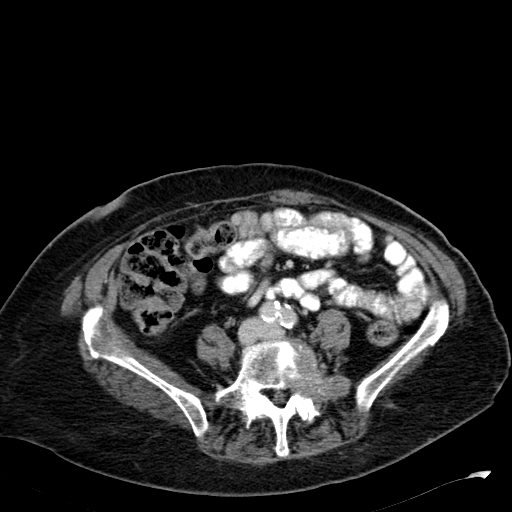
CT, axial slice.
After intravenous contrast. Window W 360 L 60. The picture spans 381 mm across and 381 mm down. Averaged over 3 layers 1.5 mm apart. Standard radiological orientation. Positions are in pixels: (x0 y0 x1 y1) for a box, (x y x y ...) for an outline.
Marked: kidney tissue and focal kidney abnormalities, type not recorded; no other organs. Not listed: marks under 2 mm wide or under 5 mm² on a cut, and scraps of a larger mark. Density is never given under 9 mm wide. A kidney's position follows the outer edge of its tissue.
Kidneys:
The slice lies below the level of the kidneys, by less than 3 cm; no kidney tissue is cut.